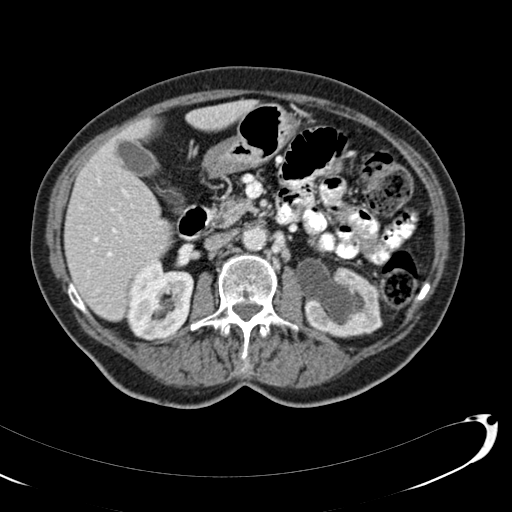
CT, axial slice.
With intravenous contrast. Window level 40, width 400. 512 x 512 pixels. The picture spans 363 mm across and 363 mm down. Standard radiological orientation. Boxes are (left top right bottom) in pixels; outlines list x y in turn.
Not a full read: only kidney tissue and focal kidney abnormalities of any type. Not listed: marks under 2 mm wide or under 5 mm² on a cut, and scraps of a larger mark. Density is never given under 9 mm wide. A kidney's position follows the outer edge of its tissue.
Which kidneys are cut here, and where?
Right kidney tissue: outline (154 258 157 258 161 262 162 270 165 274 168 274 169 272 175 271 186 272 192 278 194 284 188 316 185 322 182 324 182 326 176 331 176 333 173 334 171 337 167 337 166 339 144 340 140 337 135 336 133 331 131 330 130 325 128 324 127 313 128 307 130 307 128 306 128 300 130 299 130 288 131 284 133 283 135 275 145 264 153 260), at the level of its upper pole. Left kidney tissue: outline (339 268 351 269 356 274 364 276 372 285 374 285 378 289 379 312 381 313 382 321 381 327 379 329 373 331 372 333 361 334 360 336 340 337 333 336 332 334 324 333 323 331 315 329 307 320 305 306 307 300 309 299 319 299 324 311 330 316 331 319 340 324 345 322 348 318 348 315 353 310 361 308 362 301 356 292 350 293 345 289 337 288 336 283 333 279 334 274); the slice crosses its interpolar region.
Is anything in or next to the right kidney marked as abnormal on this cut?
None to list on this cut.
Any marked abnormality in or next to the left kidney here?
No. No focal abnormality is marked in the left kidney on this image.